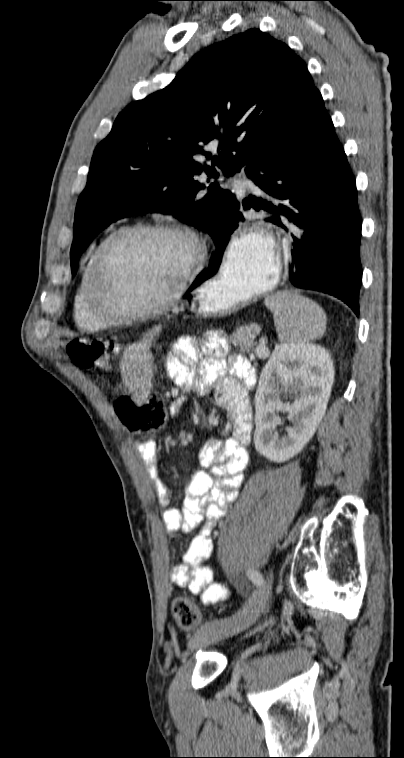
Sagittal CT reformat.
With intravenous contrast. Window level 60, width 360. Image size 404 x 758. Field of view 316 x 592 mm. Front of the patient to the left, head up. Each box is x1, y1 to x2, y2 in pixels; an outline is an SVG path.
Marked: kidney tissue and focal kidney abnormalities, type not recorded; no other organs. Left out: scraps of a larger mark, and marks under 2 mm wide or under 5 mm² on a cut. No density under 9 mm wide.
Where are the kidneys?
Left kidney tissue: outline M279 344H311L313 346L326 350L334 363L335 378L334 384L332 385L331 389V396L327 404L326 413L318 425L316 432L314 433L307 445L296 457L289 461H285L283 463H274L272 461H268L265 457L257 453L254 447V397L255 392L257 390L259 377L267 364L270 355Z.
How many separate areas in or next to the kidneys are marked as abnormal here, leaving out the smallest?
None.
The left kidney shows no marked lesion here.